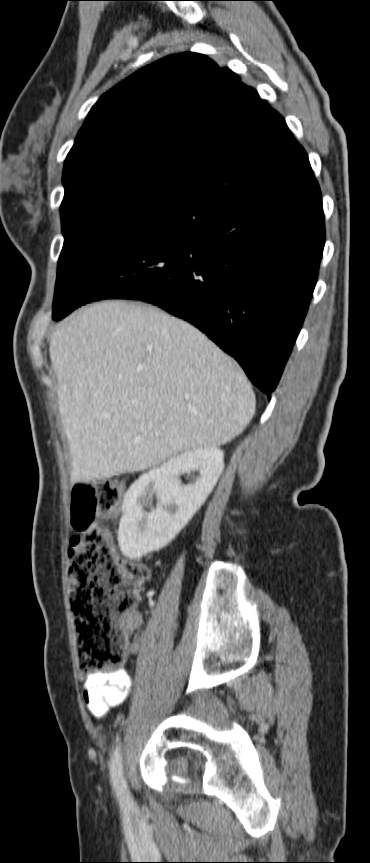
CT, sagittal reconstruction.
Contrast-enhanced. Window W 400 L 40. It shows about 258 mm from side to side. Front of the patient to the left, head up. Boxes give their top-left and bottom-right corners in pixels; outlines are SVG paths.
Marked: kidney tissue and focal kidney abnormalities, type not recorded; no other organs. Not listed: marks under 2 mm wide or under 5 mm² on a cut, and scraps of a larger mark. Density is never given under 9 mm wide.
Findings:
Right kidney x1=117 y1=445 x2=226 y2=558.
No lesion is recorded in the right kidney on this cut.